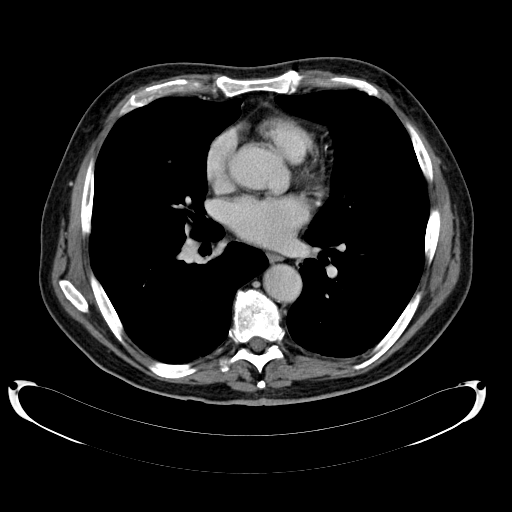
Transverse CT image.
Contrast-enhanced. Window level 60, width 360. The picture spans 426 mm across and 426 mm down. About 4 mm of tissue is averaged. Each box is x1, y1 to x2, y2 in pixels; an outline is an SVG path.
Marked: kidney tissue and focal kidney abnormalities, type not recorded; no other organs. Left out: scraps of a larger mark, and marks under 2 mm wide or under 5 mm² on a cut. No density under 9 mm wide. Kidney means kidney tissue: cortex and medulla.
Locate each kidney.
The slice lies above the level of the kidneys, by roughly 11 cm; no kidney tissue is cut.
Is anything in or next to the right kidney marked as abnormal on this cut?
No.
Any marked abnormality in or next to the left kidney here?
No.